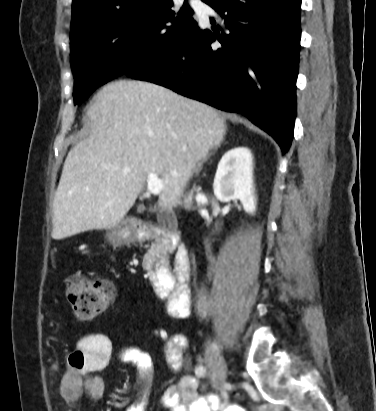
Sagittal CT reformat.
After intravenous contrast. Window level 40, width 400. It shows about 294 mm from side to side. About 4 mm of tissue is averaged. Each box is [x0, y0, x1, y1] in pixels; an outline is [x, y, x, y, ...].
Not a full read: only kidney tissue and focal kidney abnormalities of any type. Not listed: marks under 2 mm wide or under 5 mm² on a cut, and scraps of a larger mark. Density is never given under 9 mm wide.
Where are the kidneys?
Right kidney tissue: [212, 145, 259, 213].
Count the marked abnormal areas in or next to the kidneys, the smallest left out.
None.
No focal abnormality is marked in the right kidney on this image.